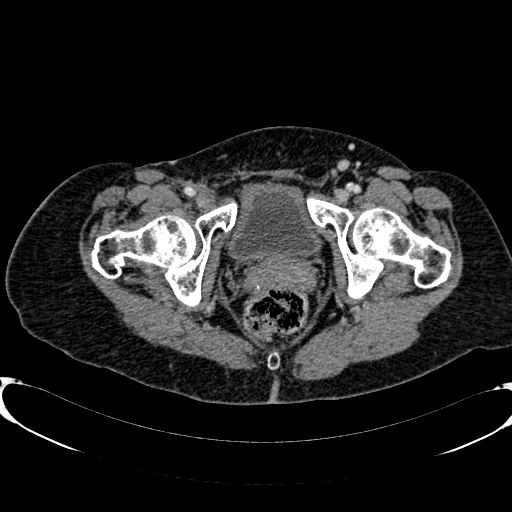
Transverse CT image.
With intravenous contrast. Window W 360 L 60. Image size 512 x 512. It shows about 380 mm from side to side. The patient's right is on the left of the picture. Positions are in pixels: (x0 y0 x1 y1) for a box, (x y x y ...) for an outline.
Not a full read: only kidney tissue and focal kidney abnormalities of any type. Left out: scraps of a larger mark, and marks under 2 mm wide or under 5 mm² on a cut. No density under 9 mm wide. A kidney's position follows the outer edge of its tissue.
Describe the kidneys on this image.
The slice lies below the level of the kidneys, by roughly 17 cm; no kidney tissue is cut.